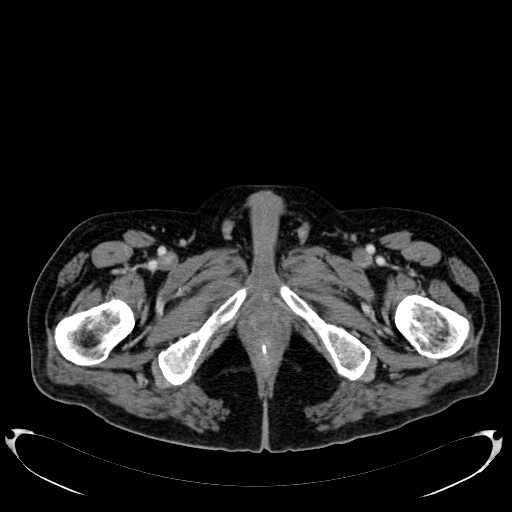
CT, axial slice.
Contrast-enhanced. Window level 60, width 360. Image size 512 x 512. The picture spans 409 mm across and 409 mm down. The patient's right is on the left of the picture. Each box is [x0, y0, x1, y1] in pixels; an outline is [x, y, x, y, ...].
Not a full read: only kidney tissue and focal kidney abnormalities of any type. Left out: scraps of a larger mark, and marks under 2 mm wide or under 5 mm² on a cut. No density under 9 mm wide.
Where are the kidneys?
The slice lies below the level of the kidneys, by roughly 24 cm; no kidney tissue is cut.
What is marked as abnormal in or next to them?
None.